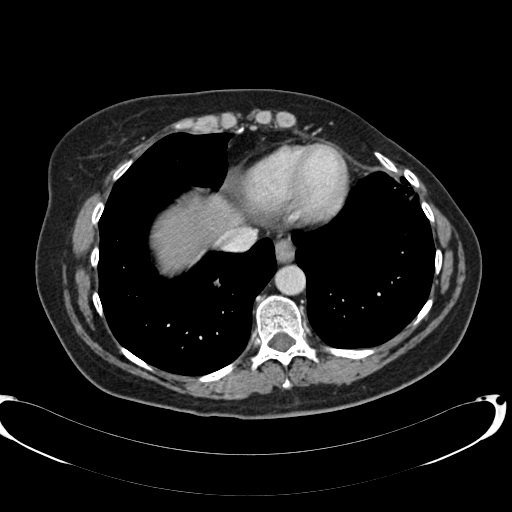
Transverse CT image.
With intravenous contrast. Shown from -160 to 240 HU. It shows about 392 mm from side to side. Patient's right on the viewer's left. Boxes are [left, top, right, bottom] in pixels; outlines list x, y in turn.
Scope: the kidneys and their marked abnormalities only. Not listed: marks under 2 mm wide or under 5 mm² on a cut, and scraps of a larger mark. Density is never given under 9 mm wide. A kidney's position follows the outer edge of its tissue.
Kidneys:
This slice is about 5 cm above the level of the kidneys and shows no kidney.